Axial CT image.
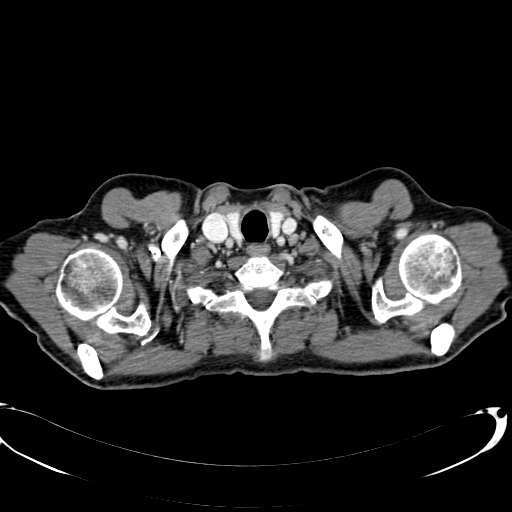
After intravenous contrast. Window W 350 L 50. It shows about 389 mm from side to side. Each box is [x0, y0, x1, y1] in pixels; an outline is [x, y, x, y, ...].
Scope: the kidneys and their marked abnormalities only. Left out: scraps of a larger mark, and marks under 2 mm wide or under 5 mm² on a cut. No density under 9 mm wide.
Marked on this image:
This slice is roughly 28 cm above the level of the kidney and shows no kidney.